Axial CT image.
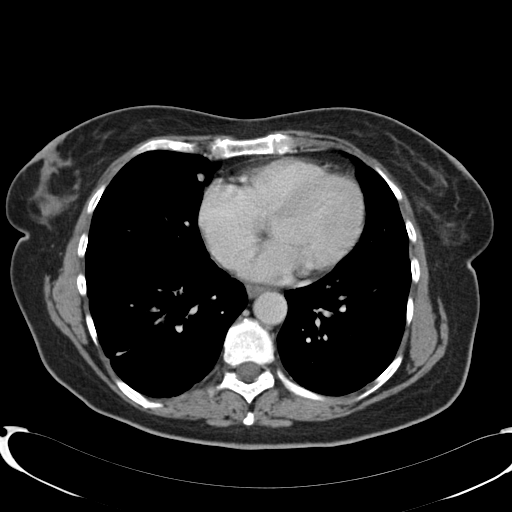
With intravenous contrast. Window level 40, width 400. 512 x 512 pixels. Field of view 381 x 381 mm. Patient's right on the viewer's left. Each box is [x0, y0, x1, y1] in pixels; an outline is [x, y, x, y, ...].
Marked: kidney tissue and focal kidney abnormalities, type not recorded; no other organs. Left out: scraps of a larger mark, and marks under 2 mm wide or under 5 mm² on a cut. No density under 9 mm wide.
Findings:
This slice is about 9 cm above the level of the kidneys and shows no kidney.